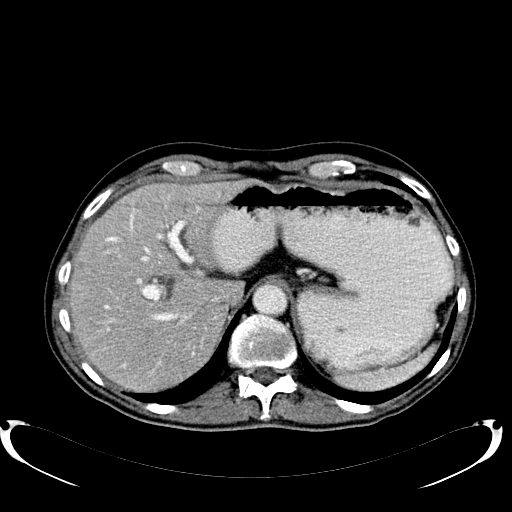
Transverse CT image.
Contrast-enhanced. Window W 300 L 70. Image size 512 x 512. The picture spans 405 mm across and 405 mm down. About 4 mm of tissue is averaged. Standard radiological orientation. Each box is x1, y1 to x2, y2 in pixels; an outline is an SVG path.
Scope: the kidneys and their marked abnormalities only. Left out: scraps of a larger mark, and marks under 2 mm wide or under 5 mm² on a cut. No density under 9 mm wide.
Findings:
The slice lies above the level of the kidney, by about 4 cm; no kidney tissue is cut.